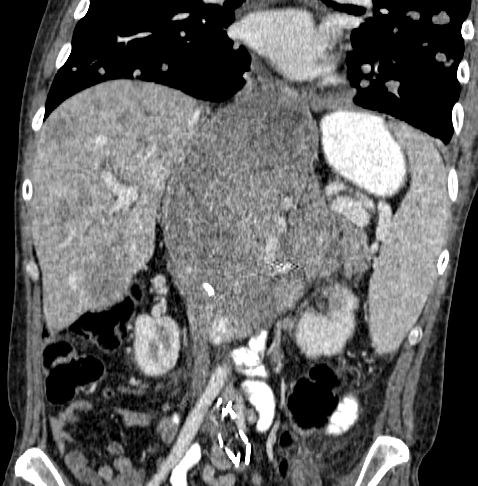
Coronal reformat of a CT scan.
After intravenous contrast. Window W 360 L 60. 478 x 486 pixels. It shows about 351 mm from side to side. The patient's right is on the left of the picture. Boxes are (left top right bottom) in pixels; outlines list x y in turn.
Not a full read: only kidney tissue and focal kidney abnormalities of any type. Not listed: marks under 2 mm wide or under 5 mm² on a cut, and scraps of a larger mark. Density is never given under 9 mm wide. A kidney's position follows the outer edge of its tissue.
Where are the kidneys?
The right renal parenchyma is at (132 313 182 378). The left renal parenchyma is at (295 288 358 355).
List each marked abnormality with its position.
No focal abnormality is marked in either kidney on this image.